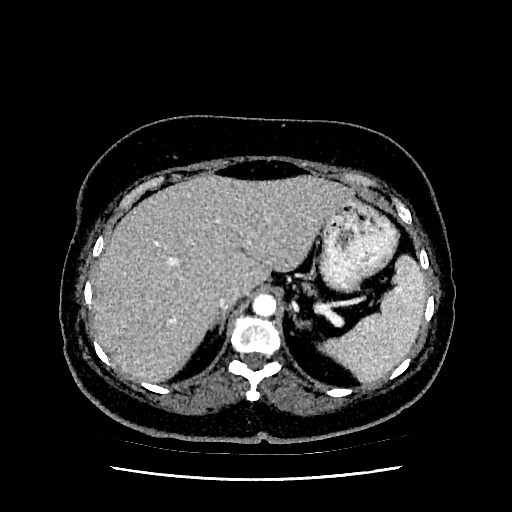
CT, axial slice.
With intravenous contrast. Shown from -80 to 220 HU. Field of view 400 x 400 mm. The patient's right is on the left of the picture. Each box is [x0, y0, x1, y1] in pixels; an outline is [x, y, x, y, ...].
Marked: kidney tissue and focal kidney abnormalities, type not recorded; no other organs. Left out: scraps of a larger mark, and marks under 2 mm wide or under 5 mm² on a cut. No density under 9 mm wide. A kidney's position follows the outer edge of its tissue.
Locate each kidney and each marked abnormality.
This slice is less than 3 cm above the level of the kidneys and shows no kidney.